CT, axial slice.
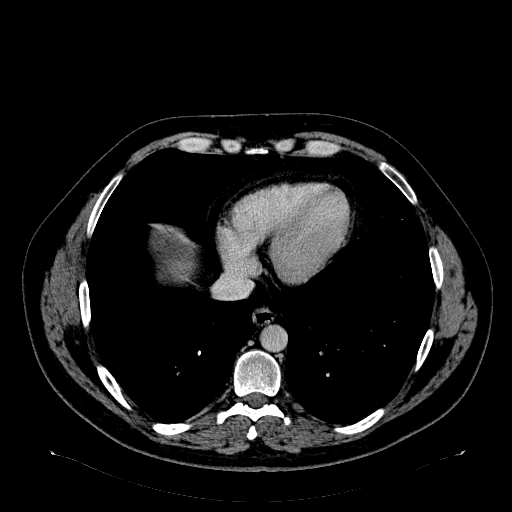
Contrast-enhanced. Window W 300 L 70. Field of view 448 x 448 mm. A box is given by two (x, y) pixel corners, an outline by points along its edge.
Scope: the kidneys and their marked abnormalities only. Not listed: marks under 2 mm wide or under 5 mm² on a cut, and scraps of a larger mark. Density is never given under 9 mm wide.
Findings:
This slice is roughly 8 cm above the level of the kidneys and shows no kidney.